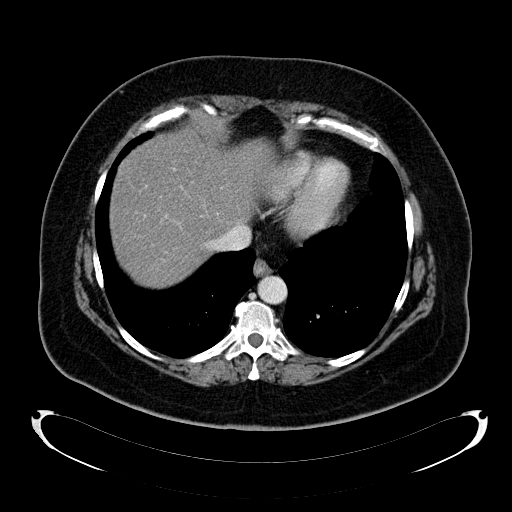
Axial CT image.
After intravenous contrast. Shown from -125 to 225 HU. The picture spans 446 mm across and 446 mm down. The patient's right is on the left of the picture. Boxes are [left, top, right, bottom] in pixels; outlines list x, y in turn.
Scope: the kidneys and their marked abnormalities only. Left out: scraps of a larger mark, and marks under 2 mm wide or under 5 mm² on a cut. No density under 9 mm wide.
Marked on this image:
No kidney is on this slice, which lies roughly 7 cm above the level of the kidneys.